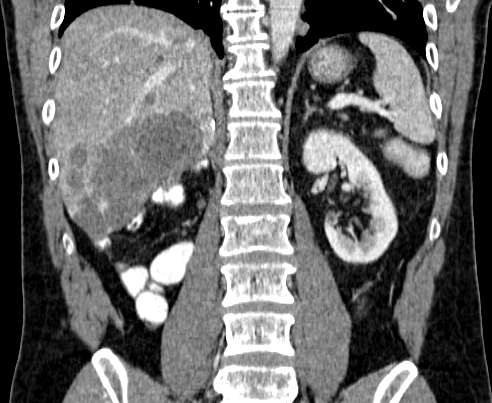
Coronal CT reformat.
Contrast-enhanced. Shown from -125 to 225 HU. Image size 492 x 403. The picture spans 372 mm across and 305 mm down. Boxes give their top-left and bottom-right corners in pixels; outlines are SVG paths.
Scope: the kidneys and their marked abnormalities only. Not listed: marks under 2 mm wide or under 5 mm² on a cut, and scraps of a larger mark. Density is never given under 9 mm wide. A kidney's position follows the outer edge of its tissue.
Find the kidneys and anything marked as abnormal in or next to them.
The right renal fossa holds no kidney. The left renal parenchyma is at x1=301 y1=127 x2=400 y2=266.
The left kidney shows no marked abnormality here.